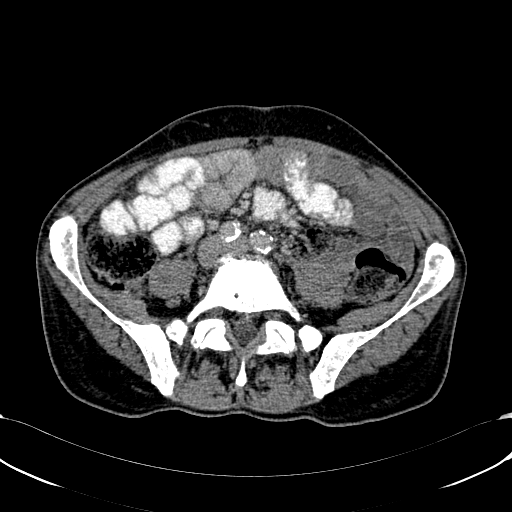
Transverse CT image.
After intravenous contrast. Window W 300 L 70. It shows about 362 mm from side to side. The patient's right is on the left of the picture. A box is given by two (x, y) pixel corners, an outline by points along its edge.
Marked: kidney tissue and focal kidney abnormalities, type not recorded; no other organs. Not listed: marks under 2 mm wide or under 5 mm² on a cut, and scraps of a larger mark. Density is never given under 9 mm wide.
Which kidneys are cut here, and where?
The slice lies below the level of the kidneys, by roughly 3 cm; no kidney tissue is cut.
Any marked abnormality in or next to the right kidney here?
No.
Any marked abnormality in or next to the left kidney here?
No.